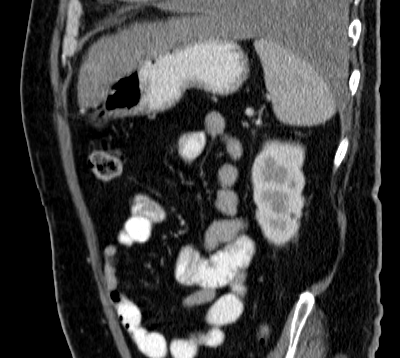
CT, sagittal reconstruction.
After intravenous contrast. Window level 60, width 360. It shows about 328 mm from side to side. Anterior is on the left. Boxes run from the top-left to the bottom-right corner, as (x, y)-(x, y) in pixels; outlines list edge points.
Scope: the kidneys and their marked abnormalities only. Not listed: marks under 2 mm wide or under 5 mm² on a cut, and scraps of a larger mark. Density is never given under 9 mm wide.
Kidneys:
Left kidney tissue: (250, 139)-(307, 247).
- 0.6 x 0.5 cm abnormality of the left kidney, posterior lower pole, at (288, 211)-(297, 221).